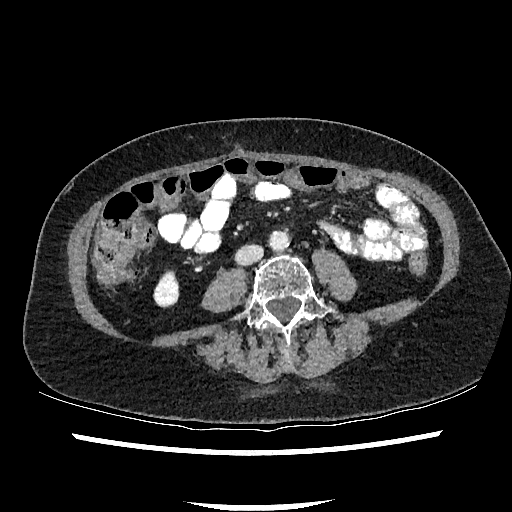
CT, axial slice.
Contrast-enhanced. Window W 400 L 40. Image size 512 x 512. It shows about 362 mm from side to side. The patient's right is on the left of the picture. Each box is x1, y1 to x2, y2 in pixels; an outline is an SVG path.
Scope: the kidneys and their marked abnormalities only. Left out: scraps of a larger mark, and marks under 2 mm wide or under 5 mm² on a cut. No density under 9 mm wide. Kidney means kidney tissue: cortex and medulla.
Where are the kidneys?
The right renal parenchyma is at x1=153 y1=271 x2=181 y2=308, cut through its lower pole. The left kidney is not seen on this cut.
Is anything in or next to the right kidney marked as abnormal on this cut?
No. The right kidney shows no marked focal abnormality here.
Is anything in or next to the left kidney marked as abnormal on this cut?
No.